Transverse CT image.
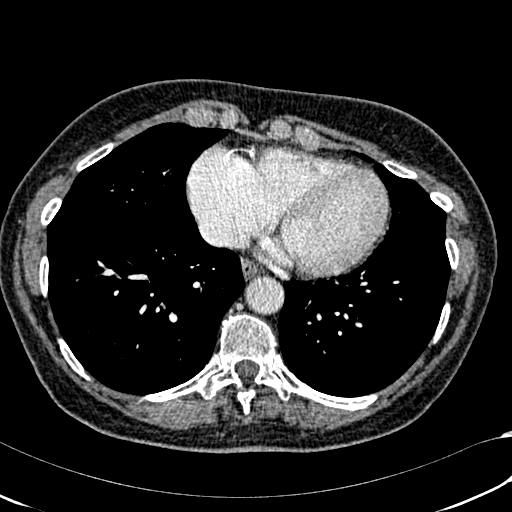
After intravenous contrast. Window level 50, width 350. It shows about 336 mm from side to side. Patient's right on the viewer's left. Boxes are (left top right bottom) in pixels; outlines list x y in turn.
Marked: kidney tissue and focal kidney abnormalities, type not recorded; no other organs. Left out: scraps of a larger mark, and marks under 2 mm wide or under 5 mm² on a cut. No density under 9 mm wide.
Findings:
No kidney is on this slice, which lies roughly 7 cm above the level of the kidneys.